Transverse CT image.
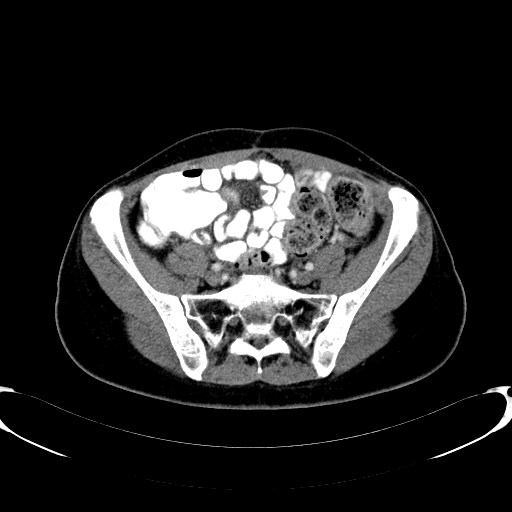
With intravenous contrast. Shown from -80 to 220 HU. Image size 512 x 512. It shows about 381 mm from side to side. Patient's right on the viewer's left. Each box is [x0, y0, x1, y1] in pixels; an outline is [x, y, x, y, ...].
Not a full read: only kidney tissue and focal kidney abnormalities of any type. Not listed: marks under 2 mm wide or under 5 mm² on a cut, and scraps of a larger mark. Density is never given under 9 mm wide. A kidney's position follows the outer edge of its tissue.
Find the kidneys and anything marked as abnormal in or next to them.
This slice is about 6 cm below the level of the kidneys and shows no kidney.